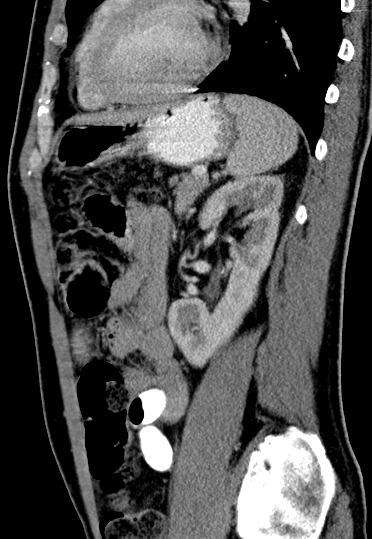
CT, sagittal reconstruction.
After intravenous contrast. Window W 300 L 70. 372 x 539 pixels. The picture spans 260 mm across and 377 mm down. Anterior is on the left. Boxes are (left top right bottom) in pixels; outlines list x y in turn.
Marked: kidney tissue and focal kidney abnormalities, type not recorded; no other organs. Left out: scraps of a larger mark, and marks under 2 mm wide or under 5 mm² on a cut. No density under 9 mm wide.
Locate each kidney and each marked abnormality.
Left kidney (166 174 285 369).
No focal abnormality is marked in the left kidney on this image.